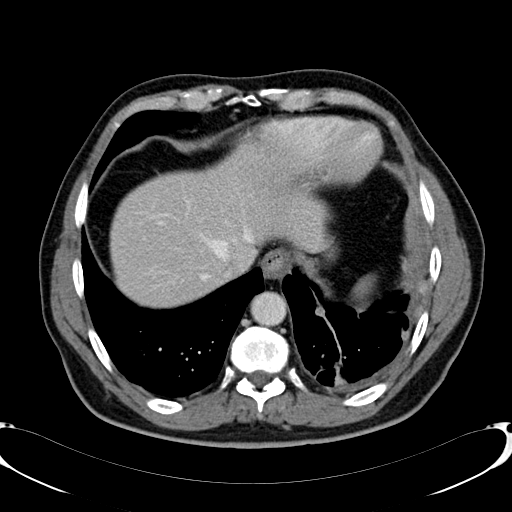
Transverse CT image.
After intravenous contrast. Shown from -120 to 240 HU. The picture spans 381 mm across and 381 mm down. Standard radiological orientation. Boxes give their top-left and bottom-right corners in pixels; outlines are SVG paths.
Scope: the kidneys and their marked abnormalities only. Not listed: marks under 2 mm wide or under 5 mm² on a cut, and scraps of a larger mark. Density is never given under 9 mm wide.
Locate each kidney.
No kidney is on this slice, which lies roughly 7 cm above the level of the kidneys.
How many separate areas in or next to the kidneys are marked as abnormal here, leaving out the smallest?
None.